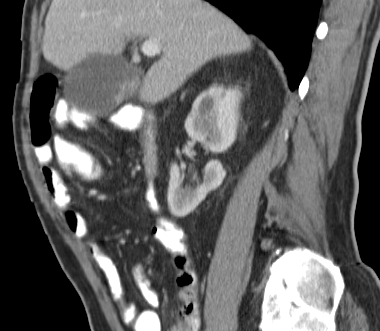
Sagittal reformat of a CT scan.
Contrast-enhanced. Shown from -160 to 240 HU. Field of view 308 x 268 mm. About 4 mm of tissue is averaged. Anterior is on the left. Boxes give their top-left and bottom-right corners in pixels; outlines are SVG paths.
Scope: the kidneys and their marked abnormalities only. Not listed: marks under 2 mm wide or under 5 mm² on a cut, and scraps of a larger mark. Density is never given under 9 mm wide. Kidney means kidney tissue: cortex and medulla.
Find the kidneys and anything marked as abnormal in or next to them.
Right kidney tissue: in two parts, outline M215 160L221 163L224 167L226 172V177L224 180L209 194L207 198L190 213L184 217H175L172 214L168 204L170 171L174 163H177L181 167L183 184L187 187H192L199 184V182L202 179V174L205 166L207 163Z and outline M217 85H220L223 88L238 87L241 89L238 96L240 102L235 125L234 140L231 146L224 152H212L204 148L200 144V140L191 137L189 135L190 133L185 129V121L191 110L193 100L205 89Z.
The right kidney has a focal abnormality of 14 x 9 mm, anterior upper pole, at x1=199 y1=97 x2=214 y2=116.
Focal abnormality of the right kidney, at x1=239 y1=123 x2=246 y2=132; seen only at its margin on this cut.